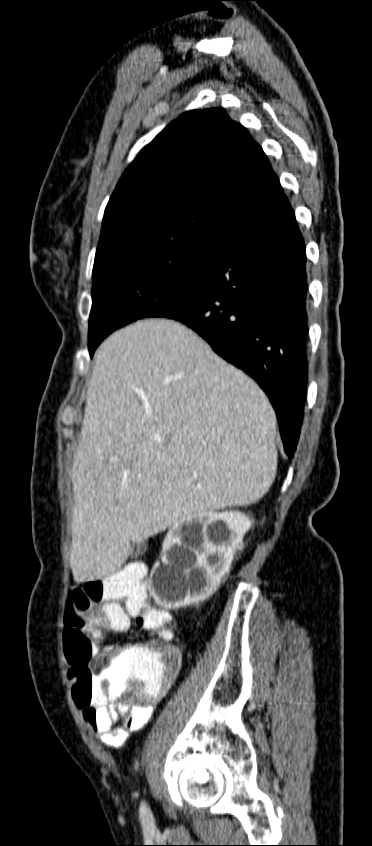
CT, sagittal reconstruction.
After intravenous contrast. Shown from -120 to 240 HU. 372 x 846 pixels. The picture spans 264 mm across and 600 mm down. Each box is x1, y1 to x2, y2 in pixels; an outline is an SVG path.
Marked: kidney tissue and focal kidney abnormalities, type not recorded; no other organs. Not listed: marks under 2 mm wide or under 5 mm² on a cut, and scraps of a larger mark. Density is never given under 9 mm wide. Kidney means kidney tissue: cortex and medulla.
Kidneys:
Right kidney x1=147 y1=510 x2=253 y2=611.
Right renal focal lesion, at x1=220 y1=573 x2=229 y2=585; seen only at its margin on this cut.